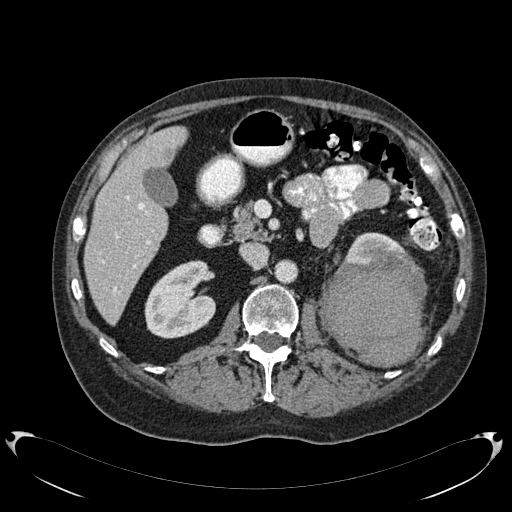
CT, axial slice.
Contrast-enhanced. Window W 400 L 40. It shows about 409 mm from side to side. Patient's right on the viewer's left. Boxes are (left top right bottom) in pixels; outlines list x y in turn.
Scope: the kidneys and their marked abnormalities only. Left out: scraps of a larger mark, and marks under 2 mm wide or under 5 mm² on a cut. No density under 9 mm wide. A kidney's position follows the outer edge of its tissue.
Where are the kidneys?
Right kidney tissue: outline (190 262 203 262 207 264 209 275 193 290 193 294 190 298 194 299 201 297 202 295 207 295 208 297 213 298 215 302 215 312 213 317 202 328 196 330 195 332 186 334 183 337 159 337 158 335 150 332 146 323 145 308 151 290 153 289 155 284 166 274 171 272 173 269 179 267 180 265), cut through its mid portion. Left kidney tissue: outline (367 233 377 233 386 235 390 239 392 239 401 245 404 251 381 249 373 255 371 263 367 266 346 263 345 262 347 254 352 247 353 243 356 241 359 235).
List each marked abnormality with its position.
95 x 86 mm abnormality of the left kidney, outline (380 249 392 249 406 252 407 255 415 263 416 268 423 275 426 284 426 296 425 295 424 300 422 298 421 301 421 328 423 330 423 338 417 348 415 356 408 362 406 362 406 364 401 364 389 368 374 367 371 365 364 364 359 357 360 354 356 350 353 348 341 347 335 341 334 336 330 331 328 333 327 327 324 323 322 324 321 317 324 287 337 273 336 270 340 268 344 262 350 264 366 266 371 262 373 254); about 60 HU inside, lower than the kidney tissue beside it (about 110 HU).
The right kidney shows no marked abnormality here.